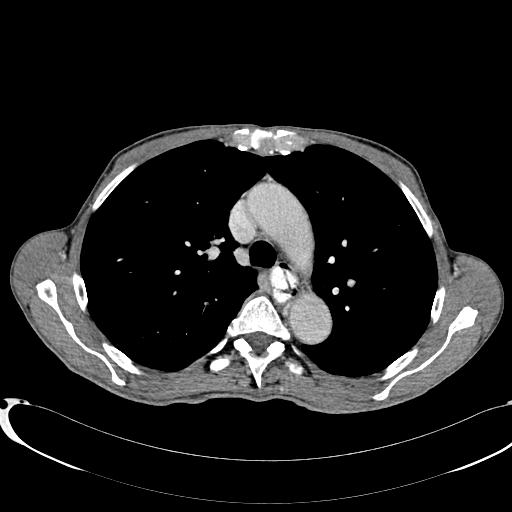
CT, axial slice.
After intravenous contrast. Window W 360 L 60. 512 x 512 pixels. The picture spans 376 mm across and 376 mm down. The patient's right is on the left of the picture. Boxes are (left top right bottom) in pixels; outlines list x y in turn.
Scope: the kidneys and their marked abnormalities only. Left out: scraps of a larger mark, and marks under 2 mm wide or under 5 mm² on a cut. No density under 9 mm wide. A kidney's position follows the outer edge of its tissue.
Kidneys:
The slice lies above the level of the kidneys, by roughly 17 cm; no kidney tissue is cut.